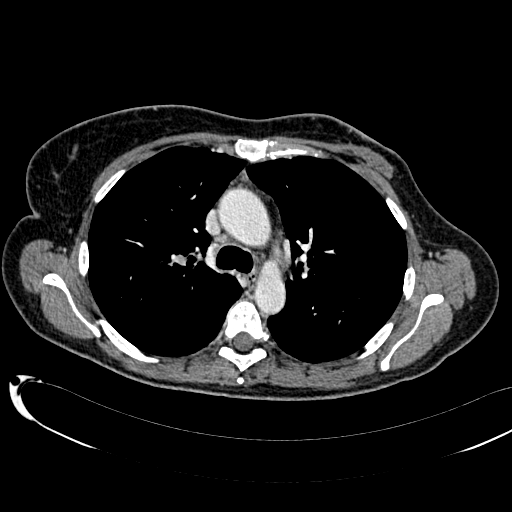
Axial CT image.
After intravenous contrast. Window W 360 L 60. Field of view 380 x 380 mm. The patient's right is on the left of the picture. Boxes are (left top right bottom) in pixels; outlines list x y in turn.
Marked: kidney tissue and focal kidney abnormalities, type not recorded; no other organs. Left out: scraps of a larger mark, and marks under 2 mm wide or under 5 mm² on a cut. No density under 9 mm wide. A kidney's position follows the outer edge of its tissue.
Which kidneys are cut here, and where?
The slice lies above the level of the kidneys, by roughly 17 cm; no kidney tissue is cut.
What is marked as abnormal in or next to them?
None.